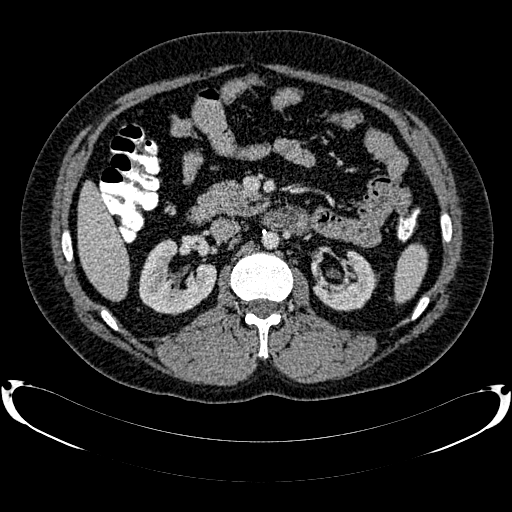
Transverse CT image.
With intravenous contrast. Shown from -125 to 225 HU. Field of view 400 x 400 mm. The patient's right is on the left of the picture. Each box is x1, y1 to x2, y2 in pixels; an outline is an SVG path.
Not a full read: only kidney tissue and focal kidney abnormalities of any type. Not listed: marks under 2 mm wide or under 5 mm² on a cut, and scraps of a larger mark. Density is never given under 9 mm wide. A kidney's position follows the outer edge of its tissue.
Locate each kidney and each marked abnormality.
Right kidney tissue: x1=138 y1=239 x2=218 y2=316. Left kidney x1=312 y1=249 x2=377 y2=313, at the level of its interpolar region.
No focal abnormality is marked in either kidney on this image.